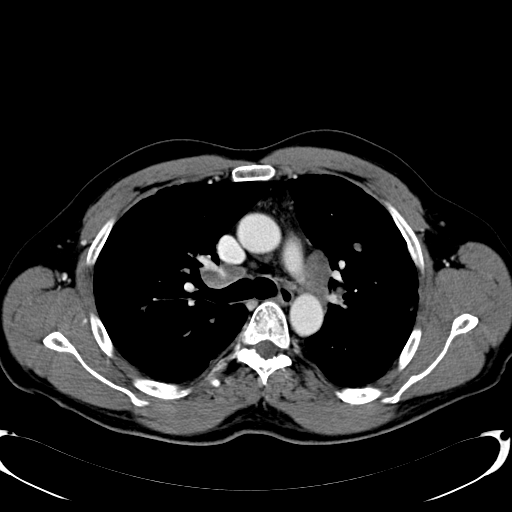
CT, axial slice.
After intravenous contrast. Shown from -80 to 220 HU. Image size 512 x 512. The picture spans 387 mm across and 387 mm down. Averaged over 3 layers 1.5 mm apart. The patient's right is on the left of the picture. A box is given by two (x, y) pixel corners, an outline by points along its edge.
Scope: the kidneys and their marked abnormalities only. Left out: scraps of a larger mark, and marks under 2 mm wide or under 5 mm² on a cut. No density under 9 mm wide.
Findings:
No kidney is on this slice, which lies about 16 cm above the level of the kidney.